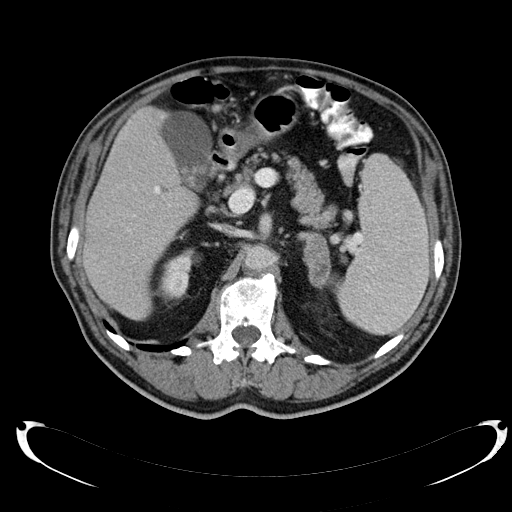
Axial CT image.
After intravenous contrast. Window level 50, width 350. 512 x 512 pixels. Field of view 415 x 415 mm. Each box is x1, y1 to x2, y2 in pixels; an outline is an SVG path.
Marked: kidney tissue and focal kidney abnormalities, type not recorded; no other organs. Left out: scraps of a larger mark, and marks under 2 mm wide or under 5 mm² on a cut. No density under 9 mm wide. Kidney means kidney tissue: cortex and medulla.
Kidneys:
Right kidney x1=158 y1=247 x2=199 y2=300; the slice crosses its upper pole. This cut lies at the very end of the left kidney.
[{"finding": "abnormality", "kidney": "right", "notes": "only its edge is cut here", "location": "x1=191 y1=253 x2=202 y2=263"}]